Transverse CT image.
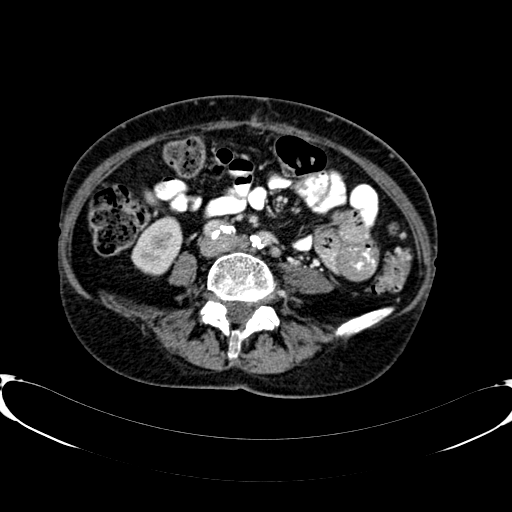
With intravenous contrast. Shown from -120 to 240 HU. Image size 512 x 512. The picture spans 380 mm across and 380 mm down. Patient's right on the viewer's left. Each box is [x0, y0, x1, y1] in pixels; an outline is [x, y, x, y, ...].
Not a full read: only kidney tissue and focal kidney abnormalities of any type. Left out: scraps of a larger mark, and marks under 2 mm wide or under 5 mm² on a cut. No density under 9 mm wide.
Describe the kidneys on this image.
Right kidney tissue: [130, 216, 185, 278]; the slice crosses its lower third. The left kidney is not seen on this cut.